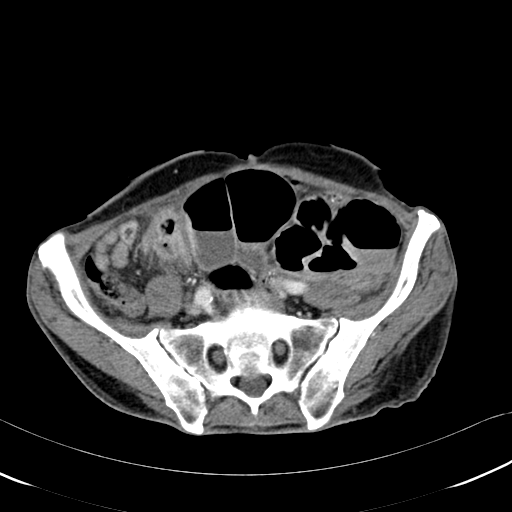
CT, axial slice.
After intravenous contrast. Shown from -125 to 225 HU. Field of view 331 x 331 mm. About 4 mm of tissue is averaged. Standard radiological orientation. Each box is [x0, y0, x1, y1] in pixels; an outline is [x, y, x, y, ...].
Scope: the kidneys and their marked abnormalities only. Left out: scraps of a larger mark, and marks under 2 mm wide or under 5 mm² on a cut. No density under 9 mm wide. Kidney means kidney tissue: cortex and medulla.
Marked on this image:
The slice lies below the level of the kidneys, by about 11 cm; no kidney tissue is cut.